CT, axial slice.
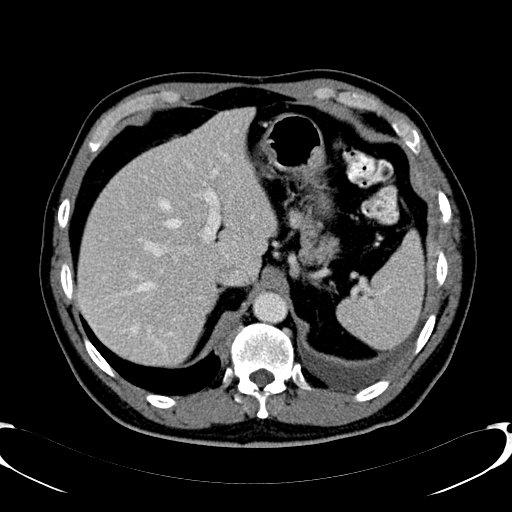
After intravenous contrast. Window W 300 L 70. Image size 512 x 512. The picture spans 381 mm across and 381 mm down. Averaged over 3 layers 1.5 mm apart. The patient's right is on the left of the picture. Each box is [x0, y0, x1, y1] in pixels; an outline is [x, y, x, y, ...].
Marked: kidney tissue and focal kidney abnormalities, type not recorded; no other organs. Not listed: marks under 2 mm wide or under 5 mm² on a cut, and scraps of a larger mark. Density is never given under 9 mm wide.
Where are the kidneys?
The slice lies above the level of the kidneys, by about 3 cm; no kidney tissue is cut.
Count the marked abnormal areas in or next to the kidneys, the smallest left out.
None.